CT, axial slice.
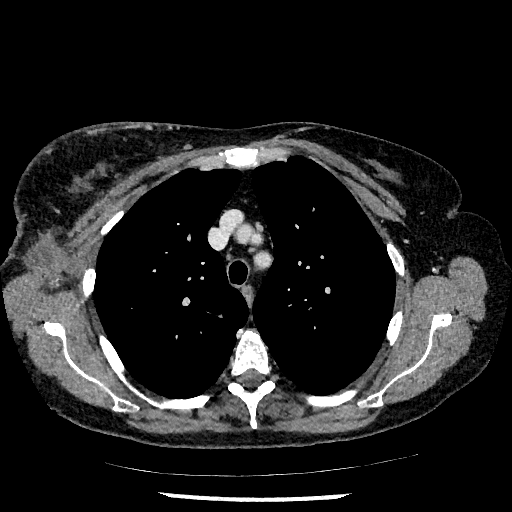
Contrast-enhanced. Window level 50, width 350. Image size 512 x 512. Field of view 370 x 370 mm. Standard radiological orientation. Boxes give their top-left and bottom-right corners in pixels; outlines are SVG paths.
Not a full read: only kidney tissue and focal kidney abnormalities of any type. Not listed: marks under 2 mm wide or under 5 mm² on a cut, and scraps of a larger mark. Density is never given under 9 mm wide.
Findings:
No kidney is on this slice, which lies about 21 cm above the level of the kidneys.